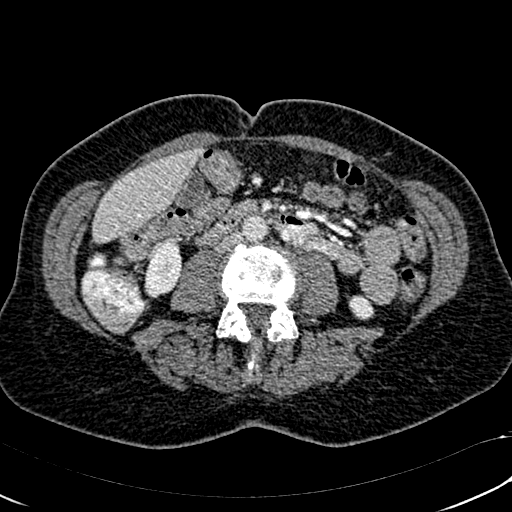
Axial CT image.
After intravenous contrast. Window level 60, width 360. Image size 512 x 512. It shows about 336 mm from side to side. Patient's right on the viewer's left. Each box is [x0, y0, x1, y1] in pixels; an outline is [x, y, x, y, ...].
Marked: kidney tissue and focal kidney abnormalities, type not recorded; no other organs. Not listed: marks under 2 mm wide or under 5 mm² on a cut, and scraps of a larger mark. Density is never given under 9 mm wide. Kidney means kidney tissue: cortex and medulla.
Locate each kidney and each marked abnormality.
The right renal parenchyma is at [142, 240, 184, 299], cut through its lower pole. Left kidney [348, 295, 375, 320], at the level of its lower pole.
No focal lesion is recorded in either kidney on this cut.